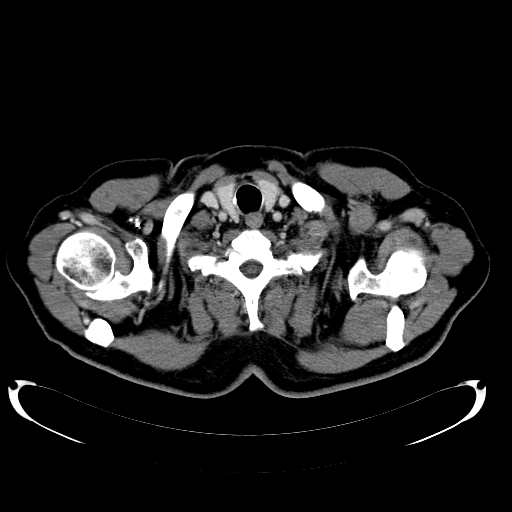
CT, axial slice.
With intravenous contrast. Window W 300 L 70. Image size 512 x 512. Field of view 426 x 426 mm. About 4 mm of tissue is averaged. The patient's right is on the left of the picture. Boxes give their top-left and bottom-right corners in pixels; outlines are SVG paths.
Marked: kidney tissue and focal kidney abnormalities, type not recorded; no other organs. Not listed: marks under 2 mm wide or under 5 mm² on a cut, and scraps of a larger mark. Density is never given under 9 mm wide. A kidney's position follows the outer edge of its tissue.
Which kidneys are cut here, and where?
This slice is about 27 cm above the level of the kidneys and shows no kidney.
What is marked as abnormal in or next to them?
None.